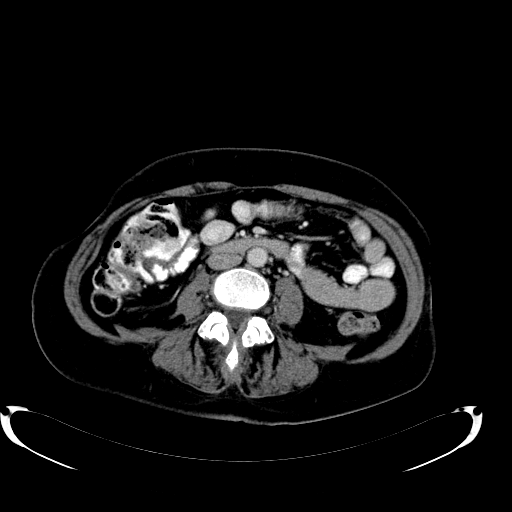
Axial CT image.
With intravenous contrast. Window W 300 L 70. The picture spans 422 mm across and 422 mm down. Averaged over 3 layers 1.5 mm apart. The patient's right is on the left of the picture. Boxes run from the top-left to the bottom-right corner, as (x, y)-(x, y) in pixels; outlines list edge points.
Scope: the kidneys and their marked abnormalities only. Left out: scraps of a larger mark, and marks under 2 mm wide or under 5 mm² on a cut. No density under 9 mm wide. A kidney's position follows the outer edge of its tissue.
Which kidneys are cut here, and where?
This slice is less than 3 cm below the level of the kidneys and shows no kidney.
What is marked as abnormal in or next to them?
None.